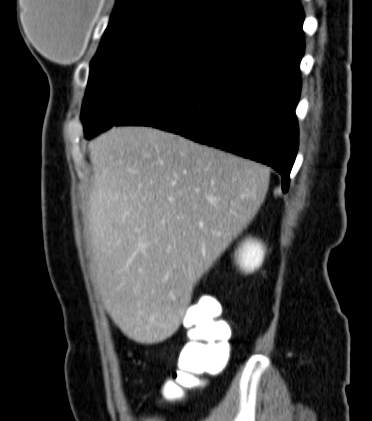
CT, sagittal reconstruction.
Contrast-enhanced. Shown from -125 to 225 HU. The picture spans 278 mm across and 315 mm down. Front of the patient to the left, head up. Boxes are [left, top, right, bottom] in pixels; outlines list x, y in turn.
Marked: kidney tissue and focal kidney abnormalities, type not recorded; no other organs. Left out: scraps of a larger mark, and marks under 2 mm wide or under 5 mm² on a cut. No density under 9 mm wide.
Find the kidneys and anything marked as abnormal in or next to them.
Right kidney tissue: outline [243, 241, 256, 241, 258, 244, 262, 245, 265, 248, 265, 254, 263, 257, 262, 266, 252, 272, 243, 270, 240, 266, 240, 264, 237, 261, 236, 253, 238, 251, 238, 247, 243, 243].
No focal abnormality is recorded in the right kidney on this cut.